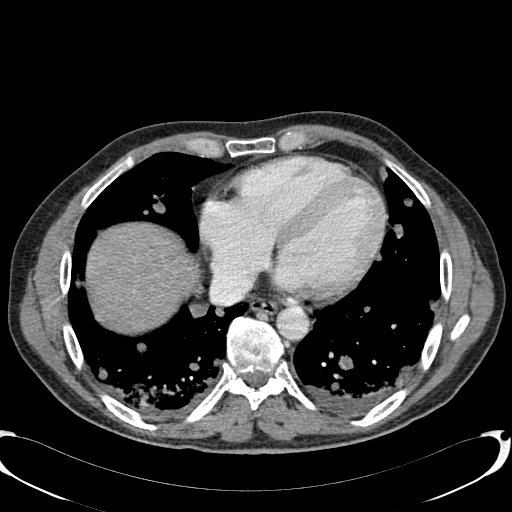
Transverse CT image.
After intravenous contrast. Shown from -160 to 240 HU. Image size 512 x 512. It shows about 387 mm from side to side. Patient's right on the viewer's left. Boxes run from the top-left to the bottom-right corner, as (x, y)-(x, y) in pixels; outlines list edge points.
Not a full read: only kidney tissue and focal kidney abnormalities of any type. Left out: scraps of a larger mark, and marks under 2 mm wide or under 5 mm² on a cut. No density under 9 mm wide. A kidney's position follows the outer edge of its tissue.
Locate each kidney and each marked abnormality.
No kidney is on this slice, which lies roughly 7 cm above the level of the kidney.